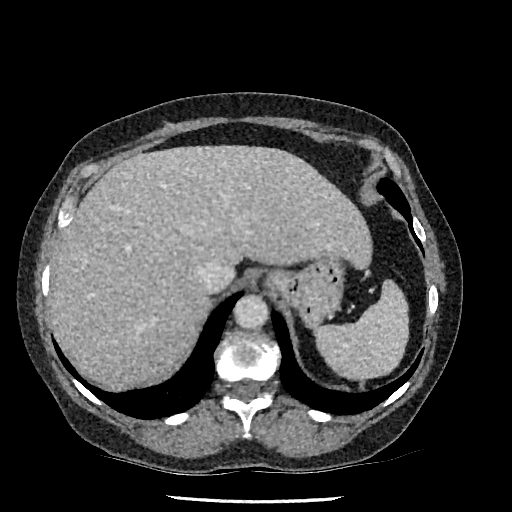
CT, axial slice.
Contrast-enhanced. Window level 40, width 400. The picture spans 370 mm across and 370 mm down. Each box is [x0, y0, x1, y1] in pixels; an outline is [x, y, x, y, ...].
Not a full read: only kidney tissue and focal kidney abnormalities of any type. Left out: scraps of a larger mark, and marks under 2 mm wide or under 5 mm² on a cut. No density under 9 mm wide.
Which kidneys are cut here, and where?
This slice is about 3 cm above the level of the kidneys and shows no kidney.
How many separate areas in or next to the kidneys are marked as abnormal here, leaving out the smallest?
None.